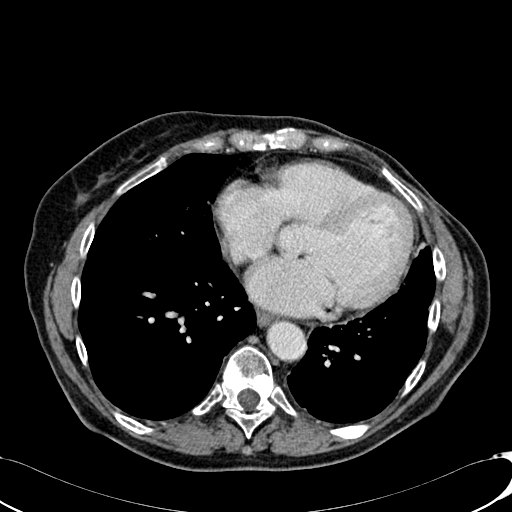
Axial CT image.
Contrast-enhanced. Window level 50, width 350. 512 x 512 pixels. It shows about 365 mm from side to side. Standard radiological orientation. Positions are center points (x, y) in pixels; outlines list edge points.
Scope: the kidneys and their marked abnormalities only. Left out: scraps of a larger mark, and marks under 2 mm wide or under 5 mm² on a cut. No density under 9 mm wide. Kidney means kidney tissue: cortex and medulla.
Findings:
This slice is roughly 6 cm above the level of the kidneys and shows no kidney.